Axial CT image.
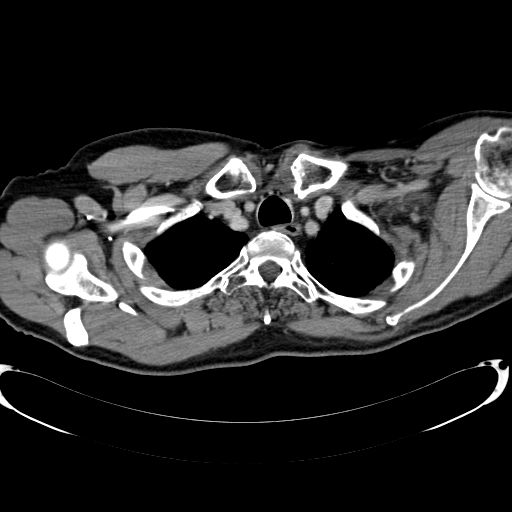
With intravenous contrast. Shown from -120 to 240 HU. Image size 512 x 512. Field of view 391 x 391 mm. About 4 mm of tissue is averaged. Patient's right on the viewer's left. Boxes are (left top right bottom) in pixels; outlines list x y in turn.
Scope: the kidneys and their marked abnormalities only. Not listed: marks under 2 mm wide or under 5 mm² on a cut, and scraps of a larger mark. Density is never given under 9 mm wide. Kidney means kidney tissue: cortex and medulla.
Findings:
No kidney is on this slice, which lies roughly 27 cm above the level of the kidneys.